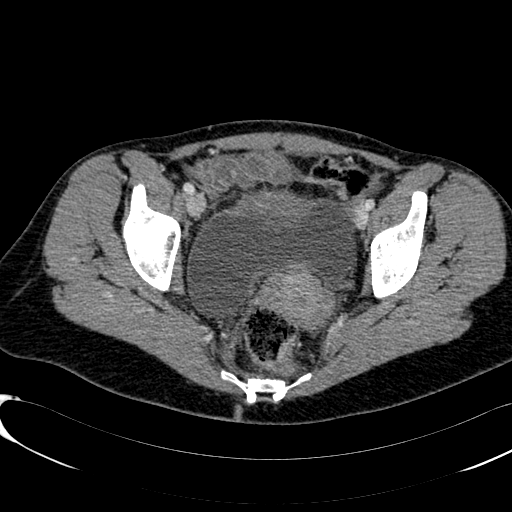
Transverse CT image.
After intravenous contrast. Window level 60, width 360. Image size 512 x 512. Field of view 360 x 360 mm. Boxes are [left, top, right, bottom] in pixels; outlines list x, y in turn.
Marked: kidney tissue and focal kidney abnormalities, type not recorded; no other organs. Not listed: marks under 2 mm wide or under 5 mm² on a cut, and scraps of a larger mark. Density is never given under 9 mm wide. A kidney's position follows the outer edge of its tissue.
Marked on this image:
This slice is about 13 cm below the level of the kidneys and shows no kidney.